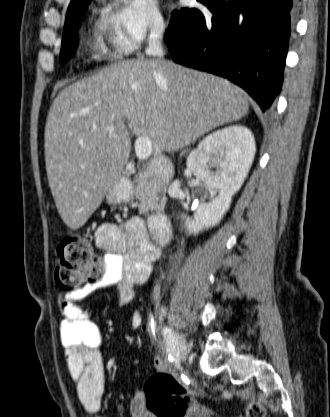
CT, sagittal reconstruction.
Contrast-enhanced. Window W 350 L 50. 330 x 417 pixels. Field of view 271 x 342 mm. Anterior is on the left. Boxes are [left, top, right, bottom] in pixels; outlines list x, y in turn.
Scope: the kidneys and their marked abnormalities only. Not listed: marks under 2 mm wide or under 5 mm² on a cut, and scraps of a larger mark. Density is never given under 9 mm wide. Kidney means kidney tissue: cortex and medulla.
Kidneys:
Right kidney tissue: [185, 122, 258, 234].
No focal abnormality is marked in the right kidney on this image.